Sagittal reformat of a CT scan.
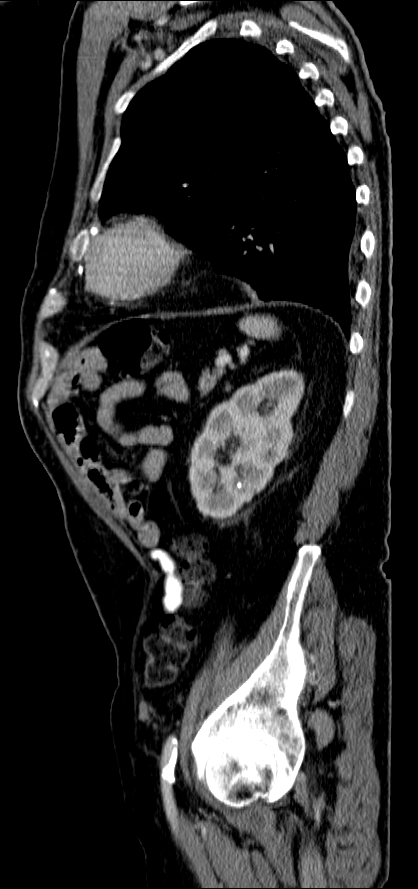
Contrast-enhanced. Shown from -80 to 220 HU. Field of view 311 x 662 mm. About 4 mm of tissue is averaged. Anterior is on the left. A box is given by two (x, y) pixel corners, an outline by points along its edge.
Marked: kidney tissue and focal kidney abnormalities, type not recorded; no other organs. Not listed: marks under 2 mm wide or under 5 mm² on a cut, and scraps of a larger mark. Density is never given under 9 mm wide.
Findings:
Left kidney (188, 369)-(306, 522).
| Finding and side | Description | Size on this cut | Attenuation | Position |
|---|---|---|---|---|
| focal lesion, left kidney | posterior lower third | 6 mm | - | (253, 488)-(261, 497) |